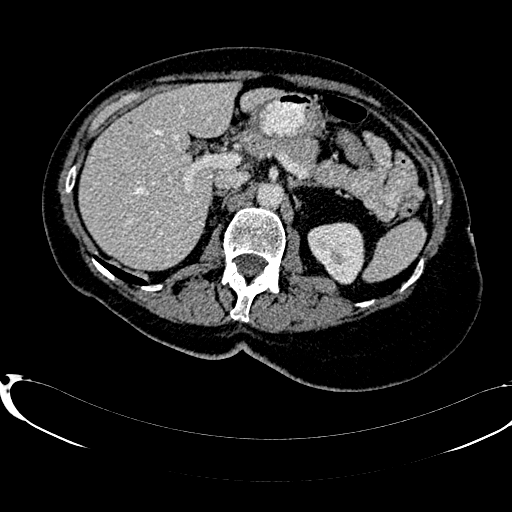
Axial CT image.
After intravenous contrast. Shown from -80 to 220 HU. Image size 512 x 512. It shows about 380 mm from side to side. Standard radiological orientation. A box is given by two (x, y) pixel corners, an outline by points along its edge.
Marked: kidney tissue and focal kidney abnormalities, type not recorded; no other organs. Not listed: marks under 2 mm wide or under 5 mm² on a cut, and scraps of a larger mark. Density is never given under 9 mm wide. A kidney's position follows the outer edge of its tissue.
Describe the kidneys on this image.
The right kidney is not seen on this cut. Left kidney tissue: outline (333, 224) (348, 224) (354, 226) (361, 233) (362, 242) (364, 243) (364, 253) (362, 254) (364, 255) (364, 260) (362, 261) (360, 271) (357, 273) (356, 278) (350, 283) (341, 283) (335, 280) (326, 271) (321, 262) (314, 256) (310, 248) (309, 234) (311, 230) (317, 228) (318, 226), at the level of its upper pole.
The left kidney shows no marked focal abnormality here.